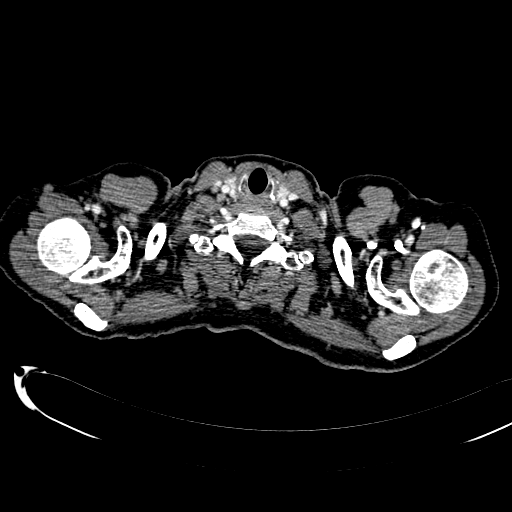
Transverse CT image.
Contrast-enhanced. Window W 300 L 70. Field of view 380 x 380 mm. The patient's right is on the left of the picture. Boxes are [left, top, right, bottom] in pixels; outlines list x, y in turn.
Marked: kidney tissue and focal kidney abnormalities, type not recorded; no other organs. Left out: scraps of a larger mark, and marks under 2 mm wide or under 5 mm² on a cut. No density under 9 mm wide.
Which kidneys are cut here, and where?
The slice lies above the level of the kidneys, by about 25 cm; no kidney tissue is cut.
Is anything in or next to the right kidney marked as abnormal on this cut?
No.
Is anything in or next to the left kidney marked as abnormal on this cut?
No.